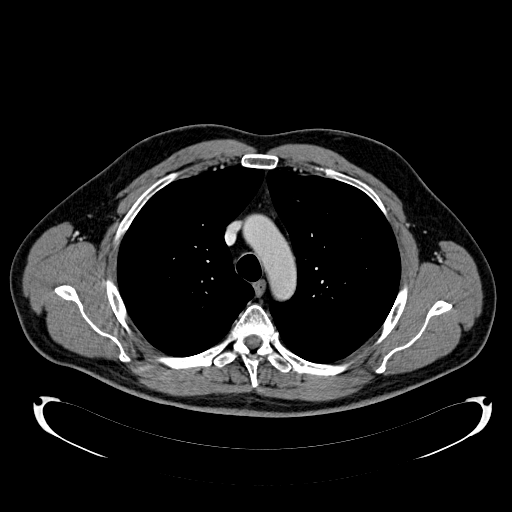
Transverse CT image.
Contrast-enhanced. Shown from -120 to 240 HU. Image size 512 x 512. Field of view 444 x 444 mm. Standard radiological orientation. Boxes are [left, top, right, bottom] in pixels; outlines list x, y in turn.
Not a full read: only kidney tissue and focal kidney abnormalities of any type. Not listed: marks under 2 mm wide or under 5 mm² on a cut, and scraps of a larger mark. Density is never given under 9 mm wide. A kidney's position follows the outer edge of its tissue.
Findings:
This slice is roughly 22 cm above the level of the kidneys and shows no kidney.